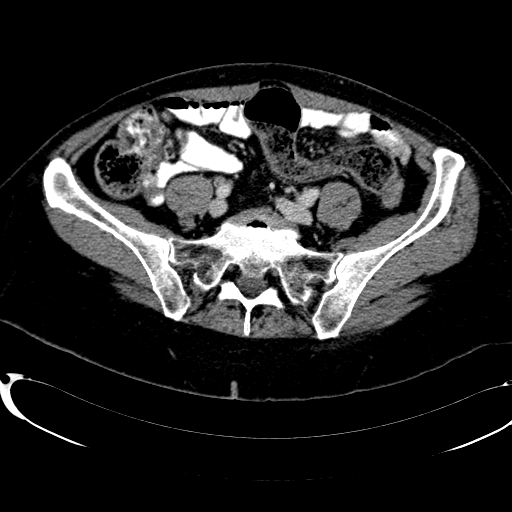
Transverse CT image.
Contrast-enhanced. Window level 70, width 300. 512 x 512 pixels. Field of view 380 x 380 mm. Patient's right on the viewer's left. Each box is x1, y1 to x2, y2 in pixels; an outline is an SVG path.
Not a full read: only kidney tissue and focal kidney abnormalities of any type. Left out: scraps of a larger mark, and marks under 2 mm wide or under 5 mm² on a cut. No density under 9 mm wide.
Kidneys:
No kidney is on this slice, which lies roughly 3 cm below the level of the kidneys.